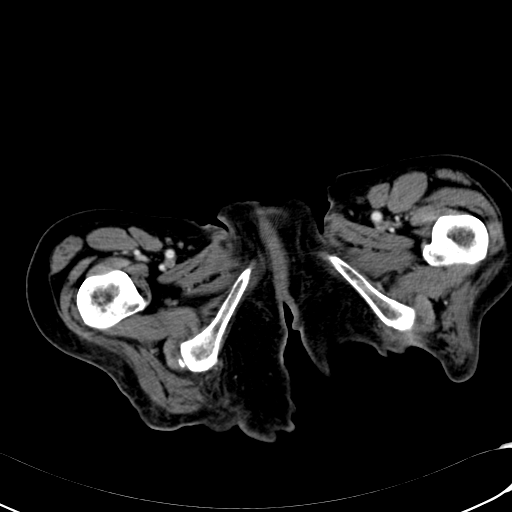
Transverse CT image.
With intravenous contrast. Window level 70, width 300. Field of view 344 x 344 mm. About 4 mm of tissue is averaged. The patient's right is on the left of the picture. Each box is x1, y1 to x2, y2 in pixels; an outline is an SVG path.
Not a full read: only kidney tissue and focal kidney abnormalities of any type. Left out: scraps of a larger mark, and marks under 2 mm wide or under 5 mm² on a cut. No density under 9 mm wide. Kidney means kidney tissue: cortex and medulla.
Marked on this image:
No kidney is on this slice, which lies roughly 22 cm below the level of the kidneys.